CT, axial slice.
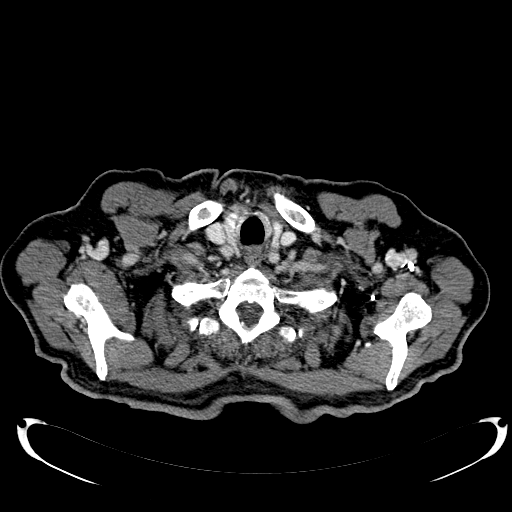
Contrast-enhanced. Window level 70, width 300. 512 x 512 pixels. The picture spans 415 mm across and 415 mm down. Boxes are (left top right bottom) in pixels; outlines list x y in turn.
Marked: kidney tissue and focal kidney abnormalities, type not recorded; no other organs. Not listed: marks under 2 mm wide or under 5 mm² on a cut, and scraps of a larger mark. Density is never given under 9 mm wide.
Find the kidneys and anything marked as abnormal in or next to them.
This slice is roughly 30 cm above the level of the kidneys and shows no kidney.